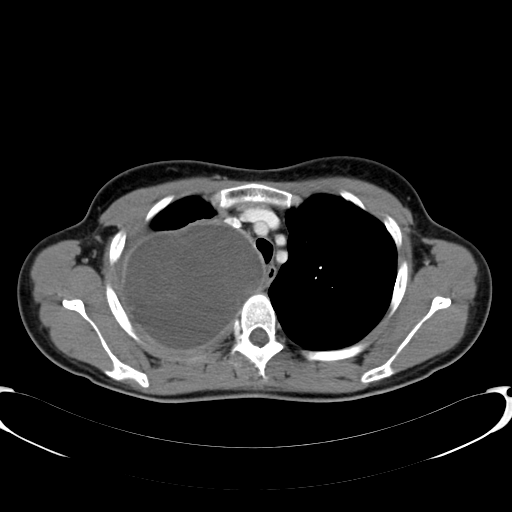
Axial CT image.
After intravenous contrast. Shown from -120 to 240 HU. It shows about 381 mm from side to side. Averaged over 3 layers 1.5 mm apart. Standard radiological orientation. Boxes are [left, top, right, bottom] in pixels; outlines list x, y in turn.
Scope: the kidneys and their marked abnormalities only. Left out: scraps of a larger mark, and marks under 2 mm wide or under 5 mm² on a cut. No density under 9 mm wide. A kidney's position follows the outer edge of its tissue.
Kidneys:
No kidney is on this slice, which lies about 20 cm above the level of the kidneys.